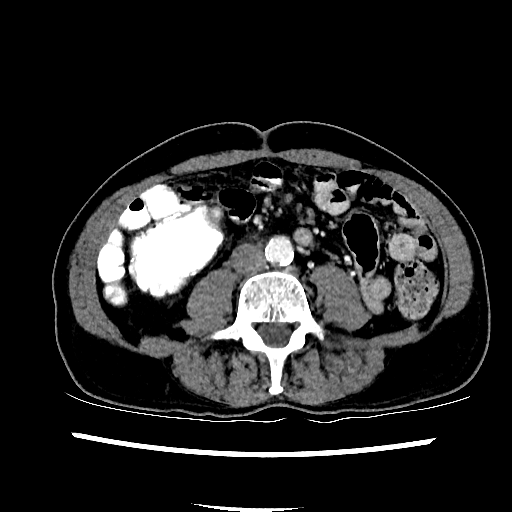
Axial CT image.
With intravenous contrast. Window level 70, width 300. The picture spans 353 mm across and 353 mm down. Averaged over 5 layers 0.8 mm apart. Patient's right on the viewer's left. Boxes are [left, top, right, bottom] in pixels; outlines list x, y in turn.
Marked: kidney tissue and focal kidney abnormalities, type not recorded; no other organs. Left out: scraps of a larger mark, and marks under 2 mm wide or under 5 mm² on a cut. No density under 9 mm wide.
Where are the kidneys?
No kidney is on this slice, which lies less than 3 cm below the level of the kidneys.
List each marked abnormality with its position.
None.